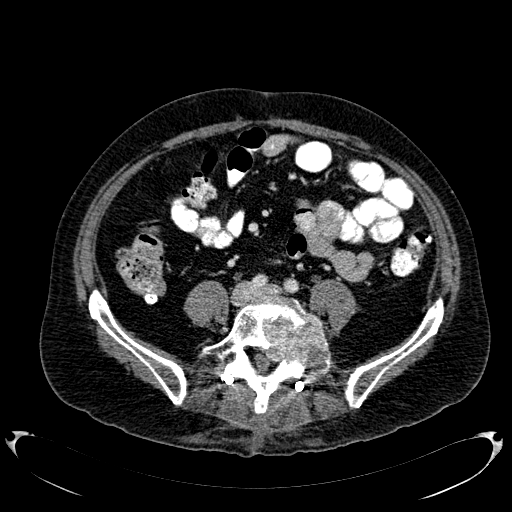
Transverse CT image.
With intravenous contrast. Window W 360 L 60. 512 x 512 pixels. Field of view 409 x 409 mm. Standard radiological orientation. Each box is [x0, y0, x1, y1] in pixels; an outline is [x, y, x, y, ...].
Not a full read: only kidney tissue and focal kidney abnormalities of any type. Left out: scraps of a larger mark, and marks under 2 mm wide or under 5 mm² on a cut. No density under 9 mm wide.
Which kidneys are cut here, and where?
No kidney is on this slice, which lies roughly 4 cm below the level of the kidneys.
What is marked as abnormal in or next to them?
None.